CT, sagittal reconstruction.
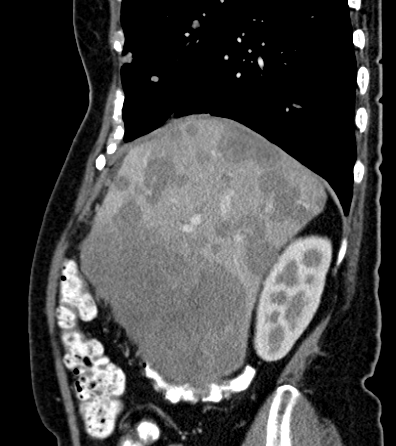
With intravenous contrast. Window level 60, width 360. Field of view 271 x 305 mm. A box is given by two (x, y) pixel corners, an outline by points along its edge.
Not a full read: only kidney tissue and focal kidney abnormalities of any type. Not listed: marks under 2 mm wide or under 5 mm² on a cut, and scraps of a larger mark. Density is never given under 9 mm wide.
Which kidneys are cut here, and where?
Right kidney tissue: outline (308, 235) (321, 236) (330, 240) (332, 243) (333, 255) (325, 277) (322, 294) (306, 329) (292, 348) (284, 357) (278, 360) (270, 362) (264, 361) (260, 357) (255, 348) (258, 305) (260, 302) (264, 283) (267, 276) (285, 248) (291, 242).
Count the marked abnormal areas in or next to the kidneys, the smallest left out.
None.
The right kidney shows no marked focal abnormality here.